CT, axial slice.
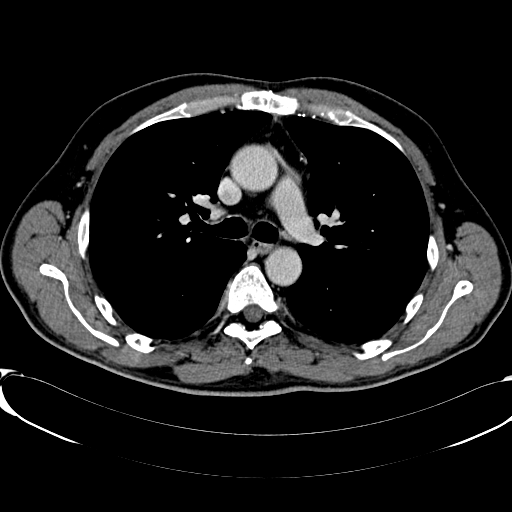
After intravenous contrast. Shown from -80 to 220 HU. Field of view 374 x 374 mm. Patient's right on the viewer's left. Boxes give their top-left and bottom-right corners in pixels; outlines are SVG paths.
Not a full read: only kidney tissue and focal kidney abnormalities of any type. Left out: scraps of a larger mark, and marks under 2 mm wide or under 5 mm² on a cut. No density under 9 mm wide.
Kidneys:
This slice is roughly 15 cm above the level of the kidneys and shows no kidney.